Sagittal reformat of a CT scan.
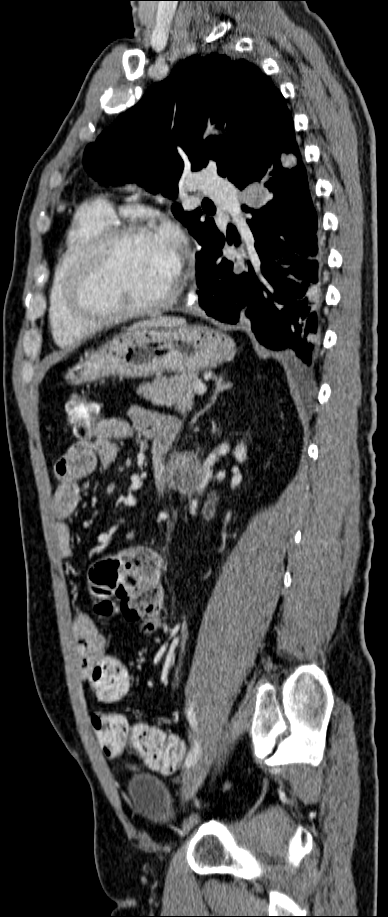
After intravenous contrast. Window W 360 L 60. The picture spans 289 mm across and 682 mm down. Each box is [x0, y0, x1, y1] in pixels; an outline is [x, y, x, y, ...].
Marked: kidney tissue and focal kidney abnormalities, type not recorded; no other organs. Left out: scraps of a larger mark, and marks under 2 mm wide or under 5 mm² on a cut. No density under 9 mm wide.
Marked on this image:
Left kidney [232, 446, 249, 460].
- 38 by 32 mm lesion of the left kidney, at [163, 451, 210, 497]; attenuation near 55 HU.